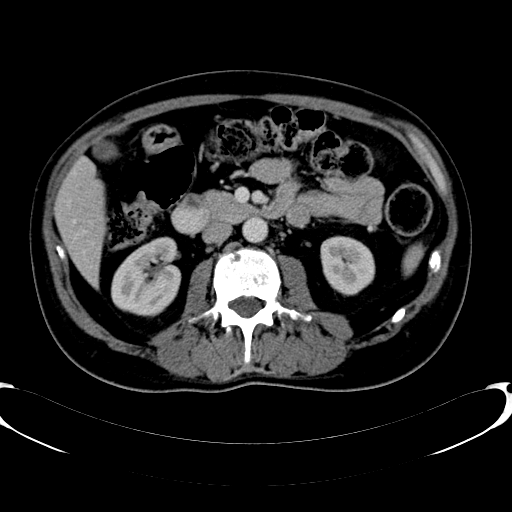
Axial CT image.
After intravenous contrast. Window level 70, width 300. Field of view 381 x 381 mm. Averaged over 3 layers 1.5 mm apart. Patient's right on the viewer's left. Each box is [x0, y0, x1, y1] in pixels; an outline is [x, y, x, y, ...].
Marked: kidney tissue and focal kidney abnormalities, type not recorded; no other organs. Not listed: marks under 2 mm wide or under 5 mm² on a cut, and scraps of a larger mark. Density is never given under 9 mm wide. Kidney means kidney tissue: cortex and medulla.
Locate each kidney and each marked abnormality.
Right kidney [109, 235, 183, 318]. Left kidney [319, 234, 377, 298], at the level of its lower third.
No focal abnormality is marked in either kidney on this image.